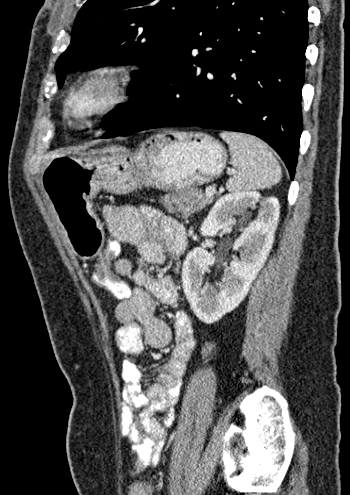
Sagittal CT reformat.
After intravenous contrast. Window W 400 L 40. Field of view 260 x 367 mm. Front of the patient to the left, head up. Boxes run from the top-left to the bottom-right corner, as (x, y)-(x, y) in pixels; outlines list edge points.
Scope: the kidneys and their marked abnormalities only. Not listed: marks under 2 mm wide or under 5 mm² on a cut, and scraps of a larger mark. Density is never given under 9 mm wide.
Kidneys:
Left kidney tissue: outline (241, 191) (256, 192) (260, 195) (261, 200) (271, 197) (278, 200) (280, 204) (280, 214) (275, 229) (274, 240) (260, 271) (250, 283) (241, 303) (234, 309) (226, 312) (218, 320) (212, 323) (206, 323) (199, 318) (194, 309) (191, 307) (189, 300) (184, 292) (182, 281) (183, 262) (190, 252) (197, 247) (203, 247) (212, 256) (209, 262) (210, 269) (205, 274) (205, 278) (209, 284) (216, 285) (224, 276) (230, 272) (228, 268) (232, 262) (241, 255) (234, 249) (236, 245) (236, 241) (241, 236) (247, 225) (254, 220) (259, 214) (260, 205) (258, 203) (254, 207) (252, 215) (235, 215) (234, 223) (226, 228) (219, 230) (215, 235) (207, 235) (203, 231) (203, 223) (220, 198) (225, 195).
No focal abnormality is marked in the left kidney on this image.